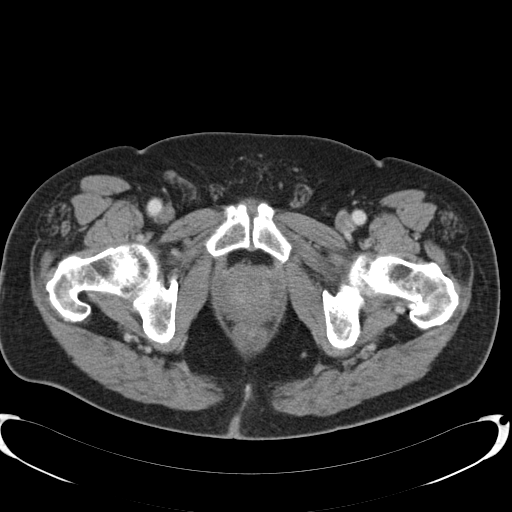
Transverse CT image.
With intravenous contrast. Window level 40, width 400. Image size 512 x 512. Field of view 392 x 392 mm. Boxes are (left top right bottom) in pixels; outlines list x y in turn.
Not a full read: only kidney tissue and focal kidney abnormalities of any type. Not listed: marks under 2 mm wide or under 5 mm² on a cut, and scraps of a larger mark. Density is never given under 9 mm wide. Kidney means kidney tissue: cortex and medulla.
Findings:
This slice is about 17 cm below the level of the kidneys and shows no kidney.